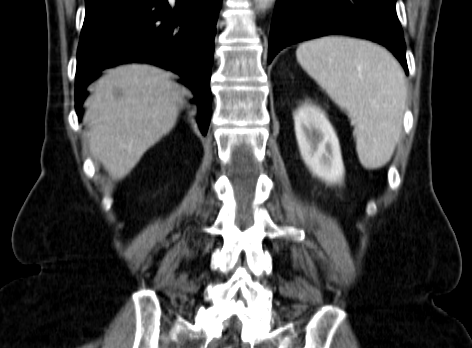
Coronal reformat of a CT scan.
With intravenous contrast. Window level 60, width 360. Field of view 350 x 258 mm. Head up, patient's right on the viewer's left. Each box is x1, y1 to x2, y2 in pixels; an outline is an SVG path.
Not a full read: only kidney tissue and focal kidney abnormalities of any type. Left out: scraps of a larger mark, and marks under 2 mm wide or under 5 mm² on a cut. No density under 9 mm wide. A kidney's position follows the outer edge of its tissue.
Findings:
No right kidney on this image. Left kidney x1=292 y1=99 x2=347 y2=186.
No focal abnormality is marked in the left kidney on this image.